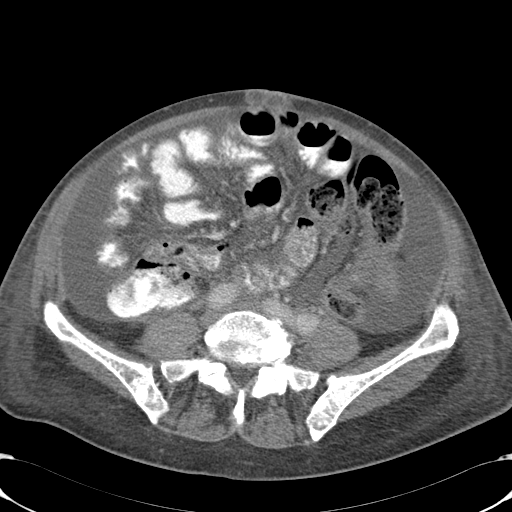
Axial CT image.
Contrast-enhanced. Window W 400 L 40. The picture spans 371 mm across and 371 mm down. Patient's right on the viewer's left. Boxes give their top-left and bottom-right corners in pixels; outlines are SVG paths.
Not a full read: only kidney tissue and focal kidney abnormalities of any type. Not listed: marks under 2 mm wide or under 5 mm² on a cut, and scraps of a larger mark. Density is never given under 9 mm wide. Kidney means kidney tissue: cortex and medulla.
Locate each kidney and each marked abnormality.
This slice is about 3 cm below the level of the kidneys and shows no kidney.